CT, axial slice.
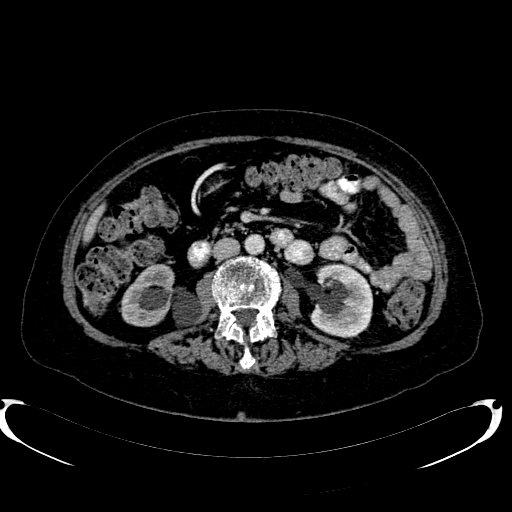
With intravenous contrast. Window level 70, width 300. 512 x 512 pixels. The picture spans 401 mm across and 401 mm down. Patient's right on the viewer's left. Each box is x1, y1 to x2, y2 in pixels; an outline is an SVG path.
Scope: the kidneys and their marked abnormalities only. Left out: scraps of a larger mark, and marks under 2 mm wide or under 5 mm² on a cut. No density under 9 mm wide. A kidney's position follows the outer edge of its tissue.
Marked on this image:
Right kidney tissue: outline M154 264H165L174 272L175 280L174 285L172 286L171 303L165 317L160 322L153 324L152 326H135L134 324L126 322L123 318V315L121 314V300L123 299L126 290L129 288L130 285L133 284L140 273L145 271L148 267L153 266Z, cut through its lower pole. Left kidney tissue: outline M327 264H345L346 266L355 269L365 278L368 282L370 289L372 290V318L370 319L368 328L358 336L341 337L329 335L328 333L322 331L321 329L315 327L312 322V313L315 308L327 309L329 312H337L342 307V300L346 296L345 288L340 283L332 281L330 280V278L317 277L318 269L320 267L326 266Z.
No abnormality is recorded in either kidney on this cut.